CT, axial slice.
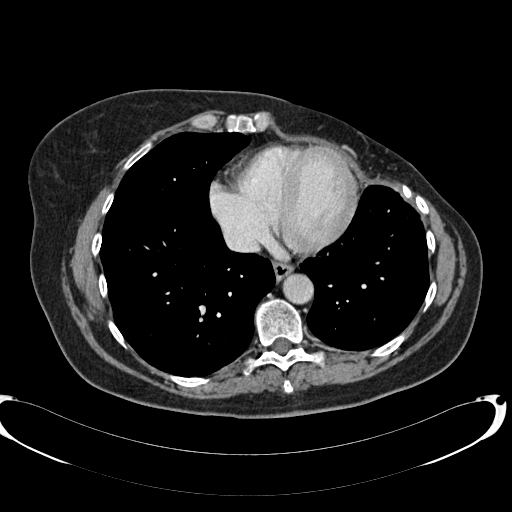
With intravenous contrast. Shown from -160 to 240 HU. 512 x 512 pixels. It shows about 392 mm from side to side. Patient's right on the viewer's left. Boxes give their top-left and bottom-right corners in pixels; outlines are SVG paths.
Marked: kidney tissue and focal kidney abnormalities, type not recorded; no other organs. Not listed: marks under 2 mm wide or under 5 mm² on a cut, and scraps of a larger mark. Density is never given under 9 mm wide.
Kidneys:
The slice lies above the level of the kidneys, by about 7 cm; no kidney tissue is cut.